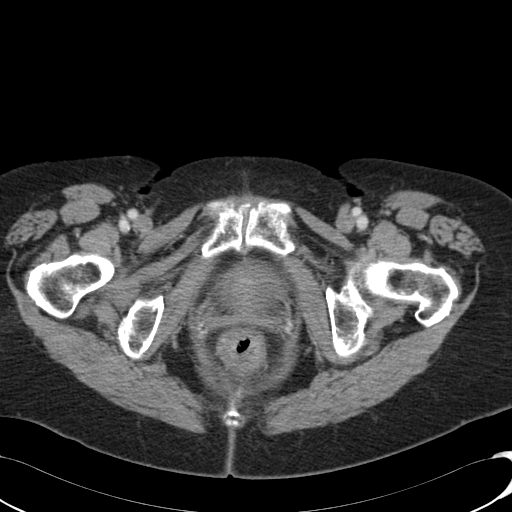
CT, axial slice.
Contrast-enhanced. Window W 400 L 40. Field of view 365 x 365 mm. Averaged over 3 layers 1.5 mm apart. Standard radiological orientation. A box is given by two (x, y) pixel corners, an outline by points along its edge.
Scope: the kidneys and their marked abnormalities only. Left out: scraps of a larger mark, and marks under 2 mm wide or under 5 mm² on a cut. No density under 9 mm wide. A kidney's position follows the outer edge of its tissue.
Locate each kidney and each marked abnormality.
No kidney is on this slice, which lies about 16 cm below the level of the kidneys.